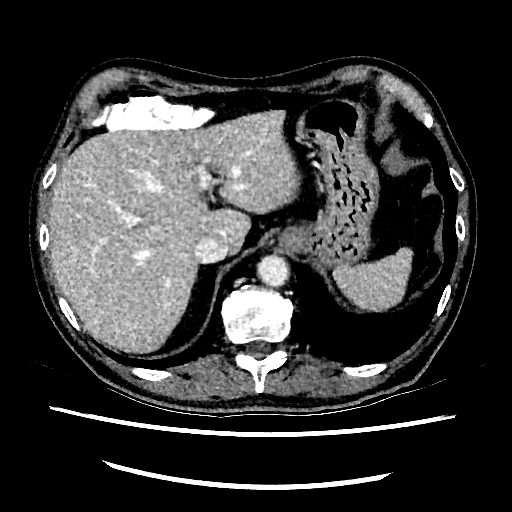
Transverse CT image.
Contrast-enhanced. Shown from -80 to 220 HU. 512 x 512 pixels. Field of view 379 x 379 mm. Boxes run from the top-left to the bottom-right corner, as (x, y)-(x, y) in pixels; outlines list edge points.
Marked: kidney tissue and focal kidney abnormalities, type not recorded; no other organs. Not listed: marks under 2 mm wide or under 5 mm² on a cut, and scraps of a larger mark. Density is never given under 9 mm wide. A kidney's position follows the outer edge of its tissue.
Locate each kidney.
No kidney is on this slice, which lies about 3 cm above the level of the kidneys.
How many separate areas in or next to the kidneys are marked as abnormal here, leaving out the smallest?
None.